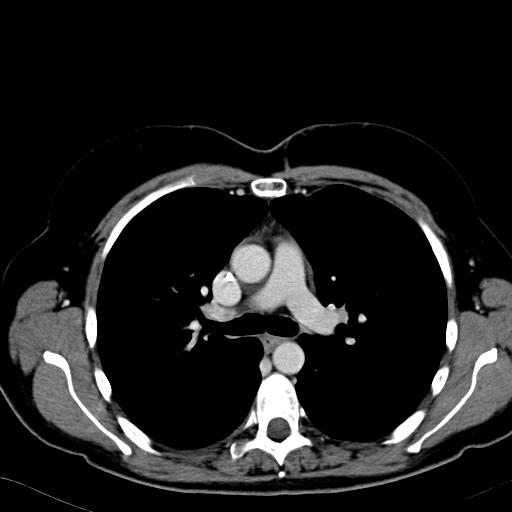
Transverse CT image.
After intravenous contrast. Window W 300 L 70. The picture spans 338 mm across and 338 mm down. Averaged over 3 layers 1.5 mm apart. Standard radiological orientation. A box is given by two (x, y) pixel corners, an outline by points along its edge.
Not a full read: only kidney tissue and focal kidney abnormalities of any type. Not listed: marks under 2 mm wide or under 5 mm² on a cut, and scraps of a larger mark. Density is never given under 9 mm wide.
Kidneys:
The slice lies above the level of the kidneys, by about 14 cm; no kidney tissue is cut.